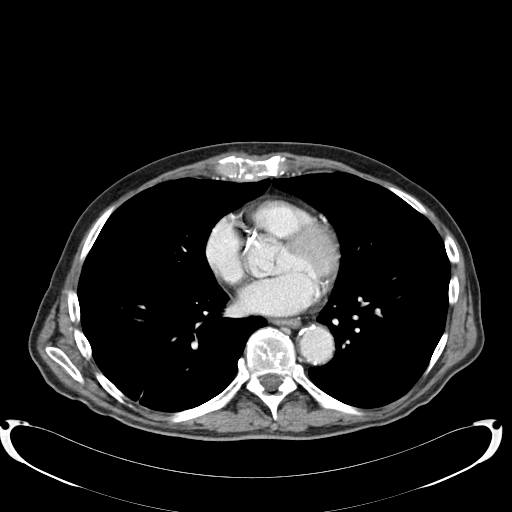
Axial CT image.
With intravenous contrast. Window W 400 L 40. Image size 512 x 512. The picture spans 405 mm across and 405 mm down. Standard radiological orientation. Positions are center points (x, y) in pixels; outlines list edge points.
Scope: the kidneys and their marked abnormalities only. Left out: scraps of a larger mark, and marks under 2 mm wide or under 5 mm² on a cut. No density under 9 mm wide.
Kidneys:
No kidney is on this slice, which lies roughly 12 cm above the level of the kidney.